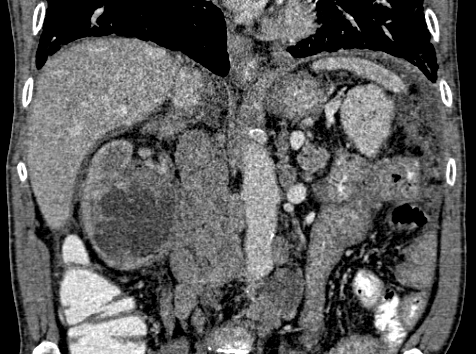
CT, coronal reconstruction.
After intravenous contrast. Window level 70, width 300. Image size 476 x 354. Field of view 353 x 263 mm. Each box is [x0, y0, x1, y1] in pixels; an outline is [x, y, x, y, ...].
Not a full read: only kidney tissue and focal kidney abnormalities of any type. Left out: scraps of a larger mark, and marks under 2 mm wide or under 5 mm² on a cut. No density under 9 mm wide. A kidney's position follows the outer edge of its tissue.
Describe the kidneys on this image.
Right kidney tissue: outline [113, 139, 127, 139, 130, 141, 133, 147, 132, 161, 125, 176, 114, 187, 111, 187, 110, 182, 108, 180, 101, 179, 98, 182, 96, 188, 108, 191, 101, 203, 103, 218, 94, 232, 93, 236, 99, 244, 99, 248, 109, 254, 115, 254, 121, 249, 128, 249, 132, 253, 140, 257, 153, 257, 150, 258, 146, 261, 145, 264, 140, 268, 111, 268, 98, 255, 97, 251, 91, 244, 83, 229, 82, 217, 80, 214, 82, 202, 82, 184, 88, 172, 91, 158, 105, 143]. The left kidney is not seen on this cut.
Right renal abnormality, at [95, 178, 113, 192]; seen only at its margin on this cut.